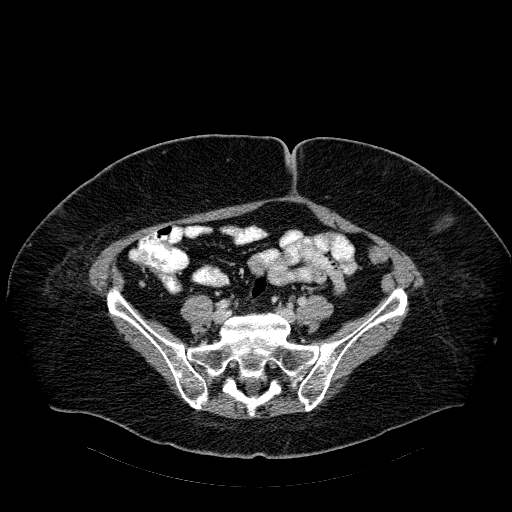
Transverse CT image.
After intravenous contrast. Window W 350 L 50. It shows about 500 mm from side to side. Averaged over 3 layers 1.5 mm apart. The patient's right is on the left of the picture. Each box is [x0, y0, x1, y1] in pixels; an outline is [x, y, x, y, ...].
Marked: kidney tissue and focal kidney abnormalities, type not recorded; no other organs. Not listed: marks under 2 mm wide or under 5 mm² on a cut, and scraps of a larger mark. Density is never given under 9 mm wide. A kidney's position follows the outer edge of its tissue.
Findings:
No kidney is on this slice, which lies about 9 cm below the level of the kidneys.